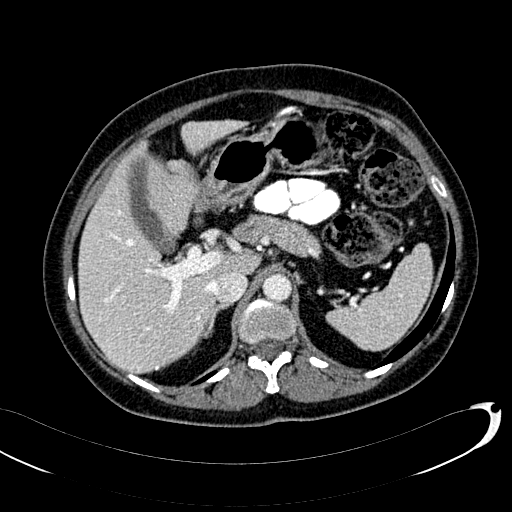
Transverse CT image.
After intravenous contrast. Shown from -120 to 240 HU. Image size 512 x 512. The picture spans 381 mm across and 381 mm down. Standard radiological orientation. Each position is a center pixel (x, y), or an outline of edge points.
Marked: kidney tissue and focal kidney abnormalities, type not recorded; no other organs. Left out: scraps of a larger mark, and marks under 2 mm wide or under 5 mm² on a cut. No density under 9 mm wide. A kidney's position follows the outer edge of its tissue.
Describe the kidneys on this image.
The slice lies above the level of the kidneys, by less than 3 cm; no kidney tissue is cut.